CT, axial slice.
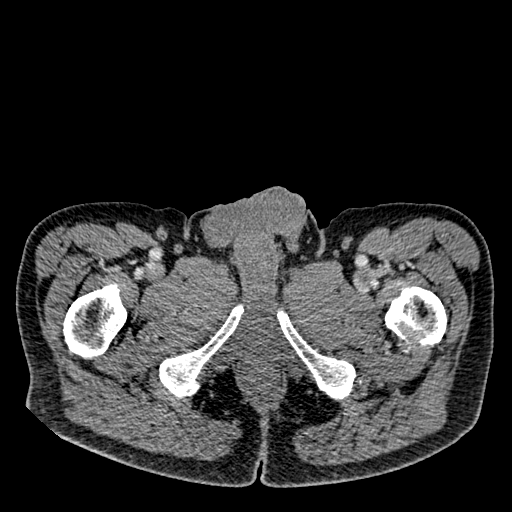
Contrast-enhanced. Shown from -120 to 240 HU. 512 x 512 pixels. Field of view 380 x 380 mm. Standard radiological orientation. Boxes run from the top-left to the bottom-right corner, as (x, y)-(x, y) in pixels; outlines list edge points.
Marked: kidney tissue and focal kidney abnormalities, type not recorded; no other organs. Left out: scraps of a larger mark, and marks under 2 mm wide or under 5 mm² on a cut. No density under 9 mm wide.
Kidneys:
The slice lies below the level of the kidney, by roughly 21 cm; no kidney tissue is cut.